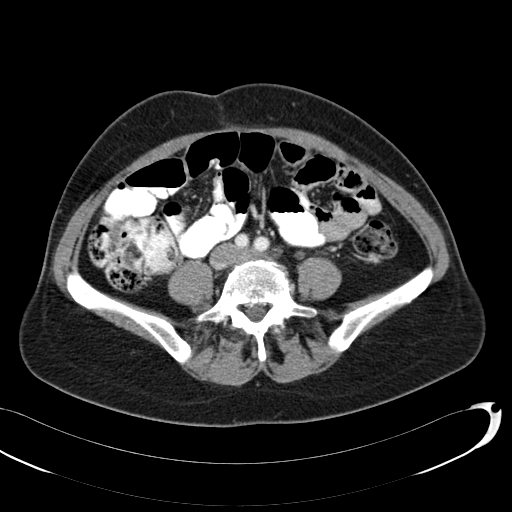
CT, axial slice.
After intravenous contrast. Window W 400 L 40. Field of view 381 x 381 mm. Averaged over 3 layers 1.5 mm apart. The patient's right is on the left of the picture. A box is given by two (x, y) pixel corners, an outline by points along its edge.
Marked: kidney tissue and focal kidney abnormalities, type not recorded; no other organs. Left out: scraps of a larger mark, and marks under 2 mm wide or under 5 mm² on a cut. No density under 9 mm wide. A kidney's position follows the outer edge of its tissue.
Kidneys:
No kidney is on this slice, which lies about 3 cm below the level of the kidneys.